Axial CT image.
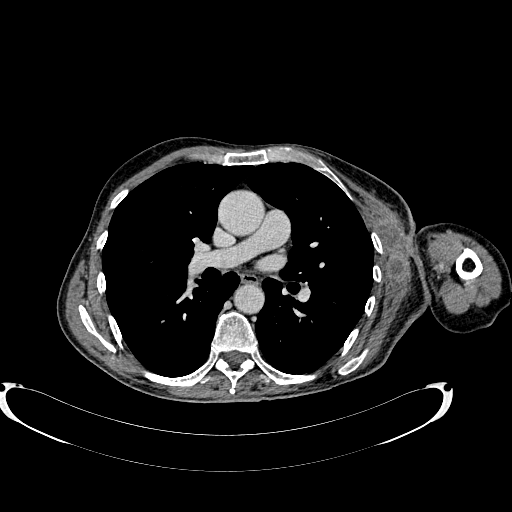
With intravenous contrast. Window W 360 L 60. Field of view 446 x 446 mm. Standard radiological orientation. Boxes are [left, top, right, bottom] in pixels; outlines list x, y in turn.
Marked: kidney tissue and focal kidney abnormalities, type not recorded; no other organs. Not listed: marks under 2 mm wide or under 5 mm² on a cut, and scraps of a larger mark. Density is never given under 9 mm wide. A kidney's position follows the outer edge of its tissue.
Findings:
The slice lies above the level of the kidneys, by roughly 16 cm; no kidney tissue is cut.